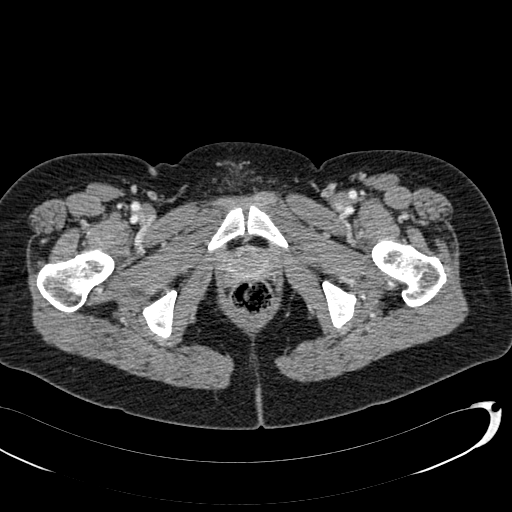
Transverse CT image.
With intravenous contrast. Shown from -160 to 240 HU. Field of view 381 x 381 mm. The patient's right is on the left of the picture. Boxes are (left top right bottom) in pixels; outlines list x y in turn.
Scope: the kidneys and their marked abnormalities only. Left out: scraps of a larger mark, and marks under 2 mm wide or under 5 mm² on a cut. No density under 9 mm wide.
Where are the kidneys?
The slice lies below the level of the kidneys, by roughly 18 cm; no kidney tissue is cut.
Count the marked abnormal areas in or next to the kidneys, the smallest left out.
None.